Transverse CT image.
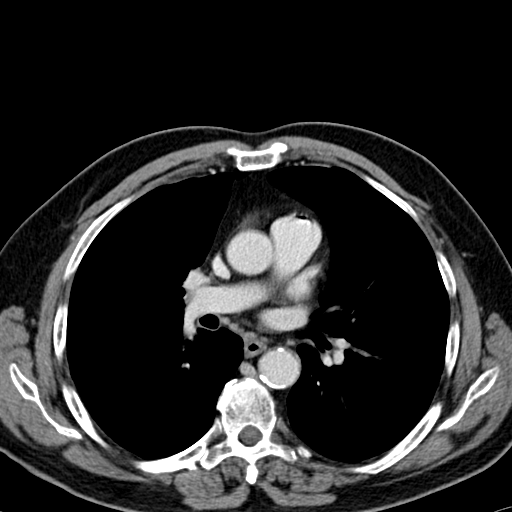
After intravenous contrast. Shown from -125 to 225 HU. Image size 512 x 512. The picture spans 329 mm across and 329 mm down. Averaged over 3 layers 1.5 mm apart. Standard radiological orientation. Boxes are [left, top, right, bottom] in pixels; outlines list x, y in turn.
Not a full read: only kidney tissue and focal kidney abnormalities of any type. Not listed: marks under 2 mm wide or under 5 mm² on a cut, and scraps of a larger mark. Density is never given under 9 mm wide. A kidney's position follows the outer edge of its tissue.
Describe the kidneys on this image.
The slice lies above the level of the kidneys, by about 12 cm; no kidney tissue is cut.